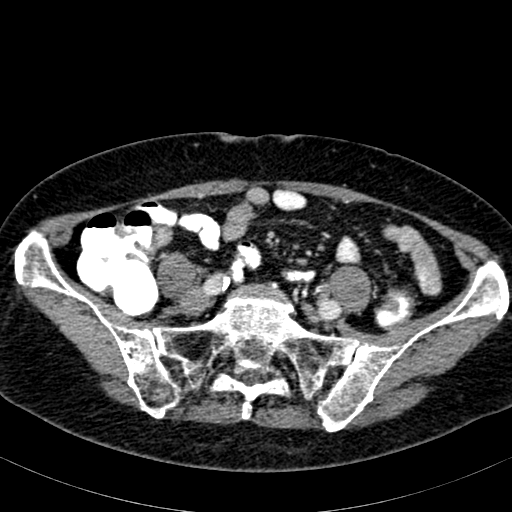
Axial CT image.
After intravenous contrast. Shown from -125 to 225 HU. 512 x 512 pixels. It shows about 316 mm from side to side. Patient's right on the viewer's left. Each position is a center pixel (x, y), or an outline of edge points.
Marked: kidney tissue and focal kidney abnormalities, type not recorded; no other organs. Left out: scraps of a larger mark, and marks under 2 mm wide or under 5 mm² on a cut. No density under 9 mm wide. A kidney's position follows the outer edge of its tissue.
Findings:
The slice lies below the level of the kidneys, by roughly 7 cm; no kidney tissue is cut.